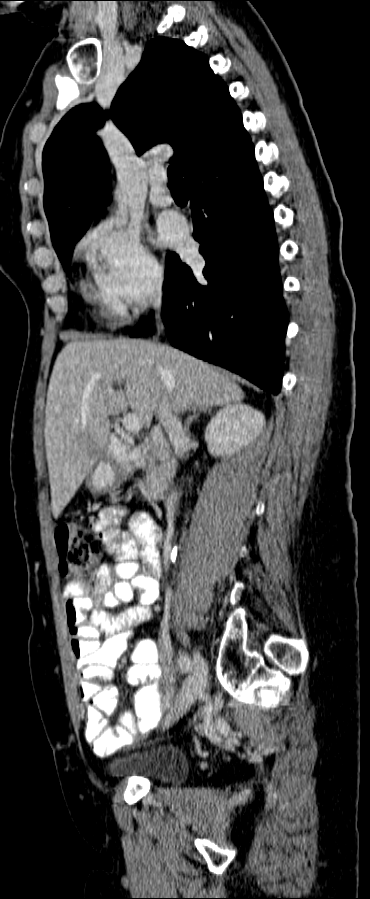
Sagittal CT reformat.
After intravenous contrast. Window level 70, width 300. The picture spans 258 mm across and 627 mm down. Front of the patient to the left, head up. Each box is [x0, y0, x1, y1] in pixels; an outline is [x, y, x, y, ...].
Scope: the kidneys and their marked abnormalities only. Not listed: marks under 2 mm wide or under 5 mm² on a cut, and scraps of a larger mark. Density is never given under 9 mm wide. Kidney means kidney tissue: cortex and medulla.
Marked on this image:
Right kidney tissue: [204, 400, 265, 458].
The right kidney shows no marked lesion here.